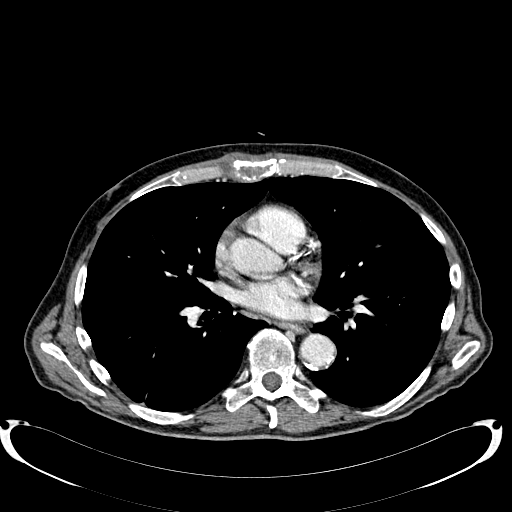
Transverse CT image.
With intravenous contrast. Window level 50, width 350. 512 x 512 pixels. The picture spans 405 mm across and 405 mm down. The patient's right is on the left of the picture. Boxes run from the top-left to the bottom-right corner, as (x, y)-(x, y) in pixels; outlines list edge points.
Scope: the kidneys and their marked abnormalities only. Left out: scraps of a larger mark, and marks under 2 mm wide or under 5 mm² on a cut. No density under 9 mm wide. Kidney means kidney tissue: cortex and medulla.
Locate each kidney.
No kidney is on this slice, which lies about 14 cm above the level of the kidney.
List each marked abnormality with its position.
None.